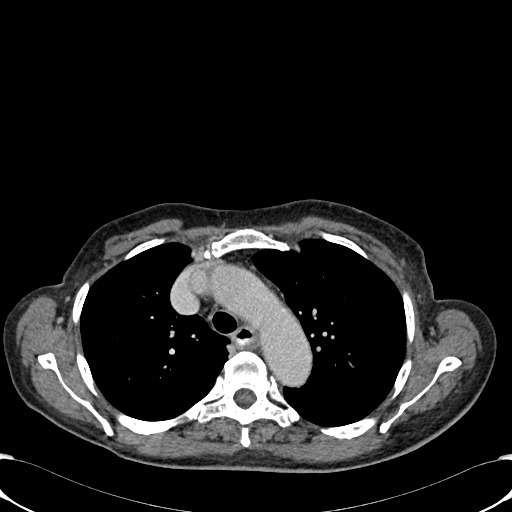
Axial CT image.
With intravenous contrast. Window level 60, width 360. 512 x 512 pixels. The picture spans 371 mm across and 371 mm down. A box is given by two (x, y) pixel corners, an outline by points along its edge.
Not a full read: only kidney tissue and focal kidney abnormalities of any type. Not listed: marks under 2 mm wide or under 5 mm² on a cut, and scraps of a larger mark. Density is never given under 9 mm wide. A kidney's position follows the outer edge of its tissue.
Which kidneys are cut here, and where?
The slice lies above the level of the kidneys, by about 22 cm; no kidney tissue is cut.
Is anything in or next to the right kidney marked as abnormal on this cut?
No.
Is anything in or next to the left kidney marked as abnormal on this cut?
No.